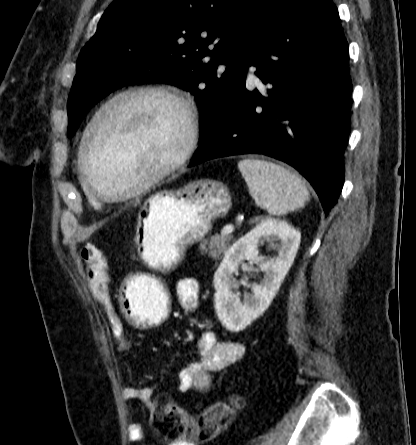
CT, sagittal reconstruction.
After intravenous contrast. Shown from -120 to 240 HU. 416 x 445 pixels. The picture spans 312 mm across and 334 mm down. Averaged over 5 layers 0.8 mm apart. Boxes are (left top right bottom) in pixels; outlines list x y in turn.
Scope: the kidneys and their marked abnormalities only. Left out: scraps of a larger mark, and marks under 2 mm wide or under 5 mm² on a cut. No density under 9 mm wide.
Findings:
The left renal parenchyma is at (211 216 303 333).
The left kidney shows no marked abnormality here.